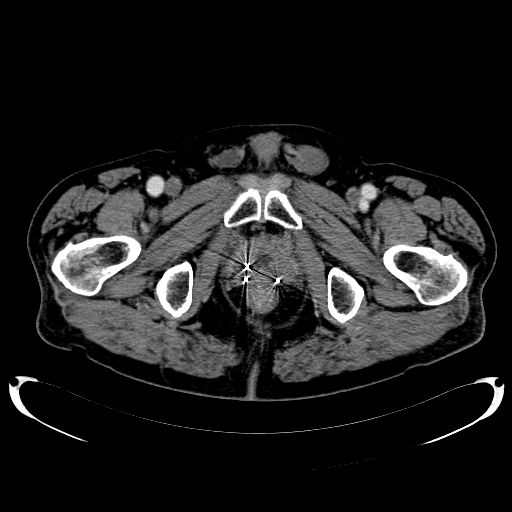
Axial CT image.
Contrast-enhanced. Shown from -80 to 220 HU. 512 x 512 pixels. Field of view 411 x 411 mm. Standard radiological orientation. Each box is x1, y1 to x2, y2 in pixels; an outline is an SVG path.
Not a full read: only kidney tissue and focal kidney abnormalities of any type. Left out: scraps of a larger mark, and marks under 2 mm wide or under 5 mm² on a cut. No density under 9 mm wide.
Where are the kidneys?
This slice is about 18 cm below the level of the kidneys and shows no kidney.
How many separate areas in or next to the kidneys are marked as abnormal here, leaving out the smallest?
None.